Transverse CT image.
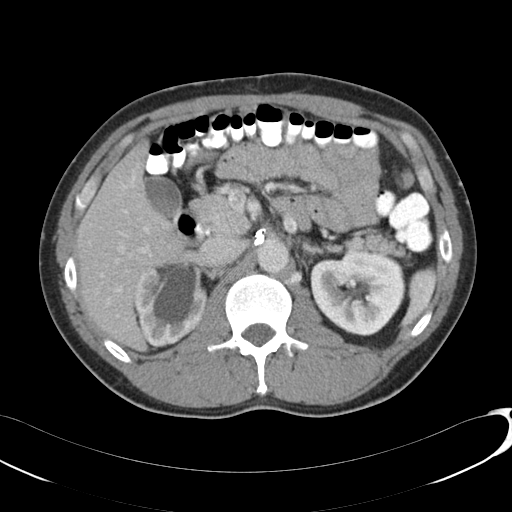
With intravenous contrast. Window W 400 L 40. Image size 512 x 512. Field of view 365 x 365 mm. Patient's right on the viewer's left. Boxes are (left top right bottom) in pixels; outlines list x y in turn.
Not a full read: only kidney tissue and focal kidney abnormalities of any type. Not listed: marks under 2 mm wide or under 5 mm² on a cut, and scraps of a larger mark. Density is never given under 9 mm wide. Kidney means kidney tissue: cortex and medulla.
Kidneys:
The right renal parenchyma is at (134 268 208 349). Left kidney tissue: (309 248 406 337).
No focal abnormality is marked in either kidney on this image.